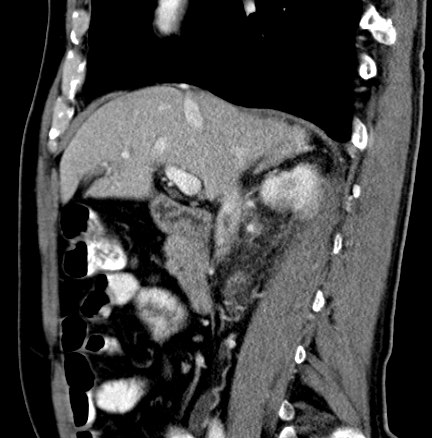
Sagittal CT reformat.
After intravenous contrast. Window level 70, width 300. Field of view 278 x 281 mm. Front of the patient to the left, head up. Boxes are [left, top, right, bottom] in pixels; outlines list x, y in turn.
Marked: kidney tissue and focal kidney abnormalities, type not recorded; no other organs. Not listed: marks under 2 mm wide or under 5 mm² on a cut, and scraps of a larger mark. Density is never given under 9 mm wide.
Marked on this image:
Right kidney [259, 163, 324, 213].